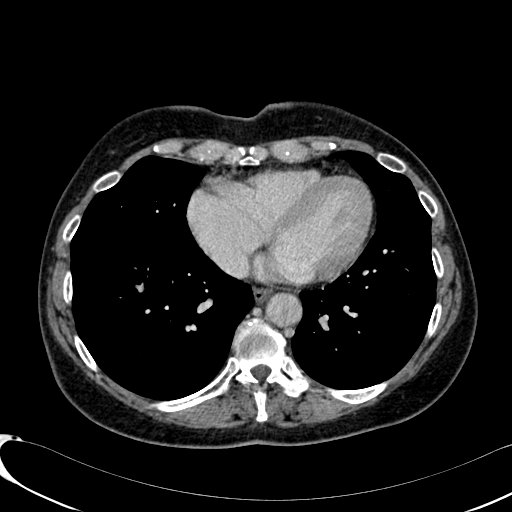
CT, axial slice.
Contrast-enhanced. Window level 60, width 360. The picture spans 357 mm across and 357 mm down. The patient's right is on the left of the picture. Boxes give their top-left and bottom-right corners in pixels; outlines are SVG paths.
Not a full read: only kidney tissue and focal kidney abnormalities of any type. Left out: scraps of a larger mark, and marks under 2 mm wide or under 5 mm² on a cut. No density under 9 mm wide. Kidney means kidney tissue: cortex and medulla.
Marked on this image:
No kidney is on this slice, which lies about 8 cm above the level of the kidneys.